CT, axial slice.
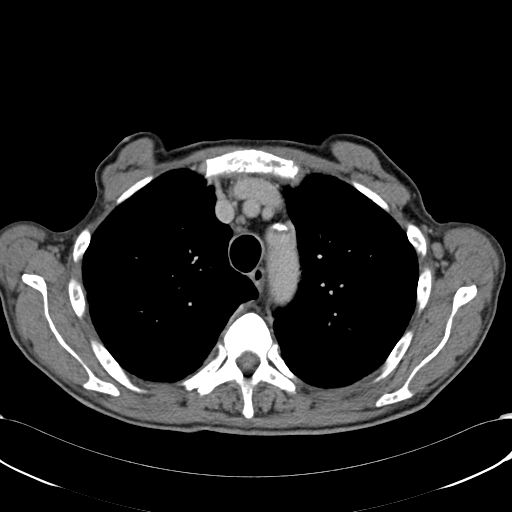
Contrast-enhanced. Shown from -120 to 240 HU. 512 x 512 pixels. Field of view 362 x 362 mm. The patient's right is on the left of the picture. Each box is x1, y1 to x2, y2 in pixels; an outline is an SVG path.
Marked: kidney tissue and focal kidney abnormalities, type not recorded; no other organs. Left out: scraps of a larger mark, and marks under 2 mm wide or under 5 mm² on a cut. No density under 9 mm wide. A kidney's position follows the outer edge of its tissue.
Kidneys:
The slice lies above the level of the kidneys, by roughly 22 cm; no kidney tissue is cut.